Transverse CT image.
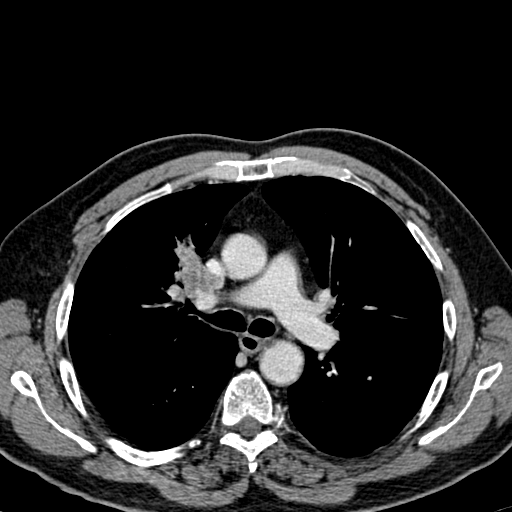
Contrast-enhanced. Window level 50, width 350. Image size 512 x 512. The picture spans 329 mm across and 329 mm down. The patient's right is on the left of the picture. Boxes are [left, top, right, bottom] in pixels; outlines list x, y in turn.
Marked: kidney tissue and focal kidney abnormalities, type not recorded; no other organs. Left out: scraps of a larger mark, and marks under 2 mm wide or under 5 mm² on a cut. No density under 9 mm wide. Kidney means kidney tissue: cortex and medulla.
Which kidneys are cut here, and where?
The slice lies above the level of the kidneys, by about 13 cm; no kidney tissue is cut.
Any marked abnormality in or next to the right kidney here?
No.
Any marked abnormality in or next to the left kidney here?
No.